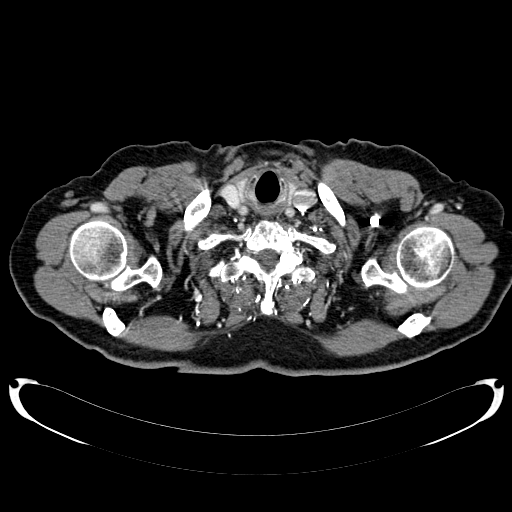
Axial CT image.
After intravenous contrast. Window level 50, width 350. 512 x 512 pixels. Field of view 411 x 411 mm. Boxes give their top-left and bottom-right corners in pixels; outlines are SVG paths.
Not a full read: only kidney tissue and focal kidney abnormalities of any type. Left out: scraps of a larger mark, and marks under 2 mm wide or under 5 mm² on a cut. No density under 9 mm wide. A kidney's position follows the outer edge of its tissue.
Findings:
The slice lies above the level of the kidneys, by about 27 cm; no kidney tissue is cut.